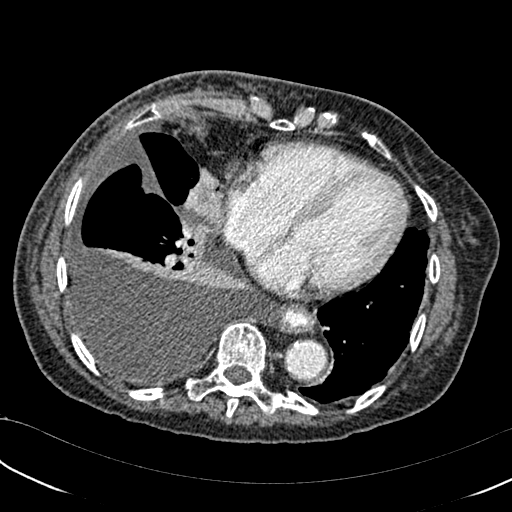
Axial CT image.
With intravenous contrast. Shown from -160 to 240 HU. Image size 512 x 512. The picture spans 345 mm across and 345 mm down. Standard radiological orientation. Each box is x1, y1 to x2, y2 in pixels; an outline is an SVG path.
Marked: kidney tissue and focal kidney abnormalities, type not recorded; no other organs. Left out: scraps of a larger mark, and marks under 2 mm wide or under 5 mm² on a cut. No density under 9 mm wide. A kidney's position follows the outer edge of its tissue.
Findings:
This slice is roughly 7 cm above the level of the kidney and shows no kidney.